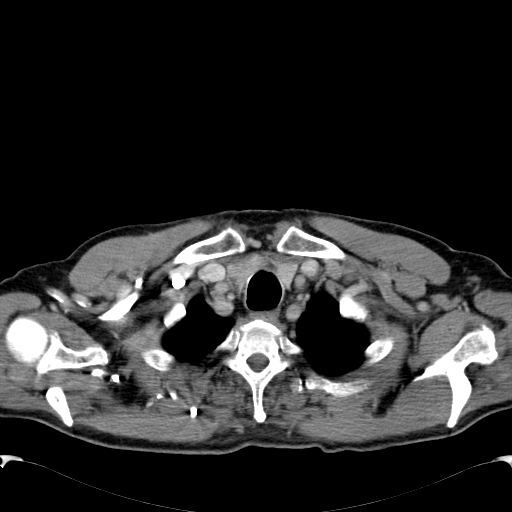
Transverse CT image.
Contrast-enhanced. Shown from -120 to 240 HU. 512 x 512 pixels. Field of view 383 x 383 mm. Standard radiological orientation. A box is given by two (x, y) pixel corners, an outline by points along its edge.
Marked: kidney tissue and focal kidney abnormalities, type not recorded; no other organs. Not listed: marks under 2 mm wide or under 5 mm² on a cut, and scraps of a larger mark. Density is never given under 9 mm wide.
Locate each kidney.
The slice lies above the level of the kidneys, by about 24 cm; no kidney tissue is cut.
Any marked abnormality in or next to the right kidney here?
No.
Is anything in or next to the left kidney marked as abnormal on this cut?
No.